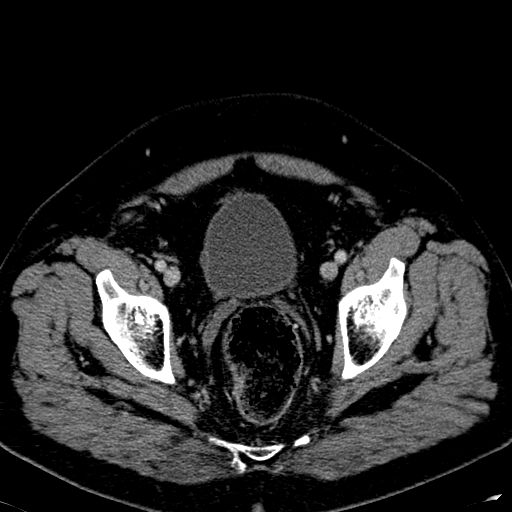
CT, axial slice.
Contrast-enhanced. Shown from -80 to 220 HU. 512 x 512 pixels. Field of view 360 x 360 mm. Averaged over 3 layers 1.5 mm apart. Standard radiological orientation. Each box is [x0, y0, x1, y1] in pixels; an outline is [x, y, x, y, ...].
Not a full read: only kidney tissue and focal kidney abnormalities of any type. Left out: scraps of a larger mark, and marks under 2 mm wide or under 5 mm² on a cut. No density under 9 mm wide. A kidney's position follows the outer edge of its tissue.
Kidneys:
The slice lies below the level of the kidneys, by about 15 cm; no kidney tissue is cut.